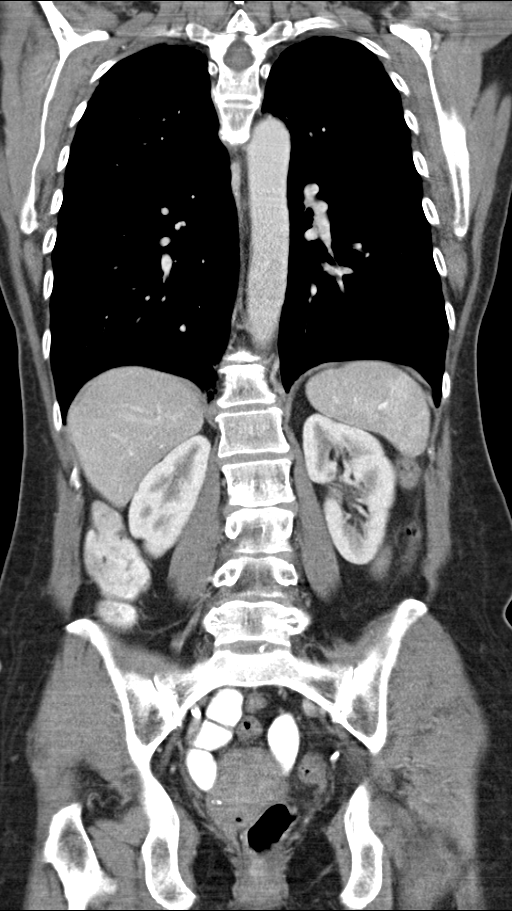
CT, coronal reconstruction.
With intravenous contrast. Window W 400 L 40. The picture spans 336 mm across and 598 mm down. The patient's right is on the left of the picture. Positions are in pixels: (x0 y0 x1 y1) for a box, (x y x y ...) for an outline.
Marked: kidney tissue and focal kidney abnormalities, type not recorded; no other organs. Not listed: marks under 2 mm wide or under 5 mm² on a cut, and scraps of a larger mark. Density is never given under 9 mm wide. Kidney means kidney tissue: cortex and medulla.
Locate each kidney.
Right kidney tissue: outline (197 434 205 436 211 443 205 478 200 493 177 540 161 557 151 556 148 554 144 543 140 539 134 538 131 534 128 525 130 503 139 487 141 479 168 453 181 443). Left kidney tissue: outline (313 414 321 414 337 422 368 432 381 445 385 456 394 469 394 503 388 512 387 524 384 530 383 540 377 551 367 564 358 565 345 559 338 551 330 537 329 528 326 523 325 513 325 505 328 499 335 500 340 504 342 509 348 514 347 522 356 527 360 527 365 521 364 514 368 509 364 503 362 493 355 487 356 483 353 477 347 471 343 464 343 454 340 451 333 449 330 452 330 458 337 464 337 469 330 480 326 484 319 484 311 480 304 457 303 429 306 421).
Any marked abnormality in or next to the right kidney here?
No. No focal abnormality is marked in the right kidney on this image.
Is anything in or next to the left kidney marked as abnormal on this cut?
No. No focal abnormality is recorded in the left kidney on this cut.